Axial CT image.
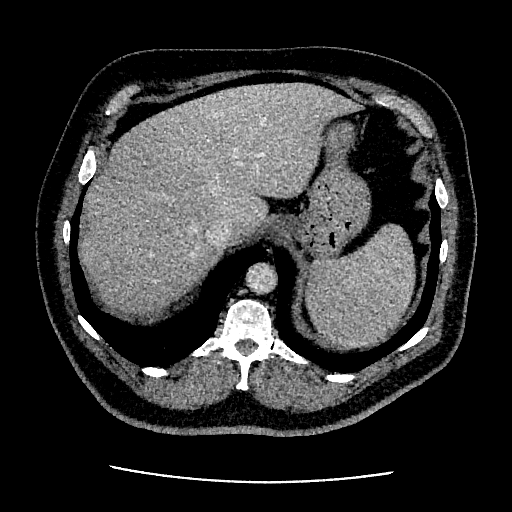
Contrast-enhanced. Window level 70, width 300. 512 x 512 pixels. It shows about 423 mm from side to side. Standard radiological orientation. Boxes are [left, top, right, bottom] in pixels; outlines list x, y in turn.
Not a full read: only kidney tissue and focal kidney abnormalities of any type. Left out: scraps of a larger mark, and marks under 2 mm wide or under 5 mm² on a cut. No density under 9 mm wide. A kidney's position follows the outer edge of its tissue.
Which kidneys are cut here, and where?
The slice lies above the level of the kidneys, by about 3 cm; no kidney tissue is cut.
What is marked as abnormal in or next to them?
None.